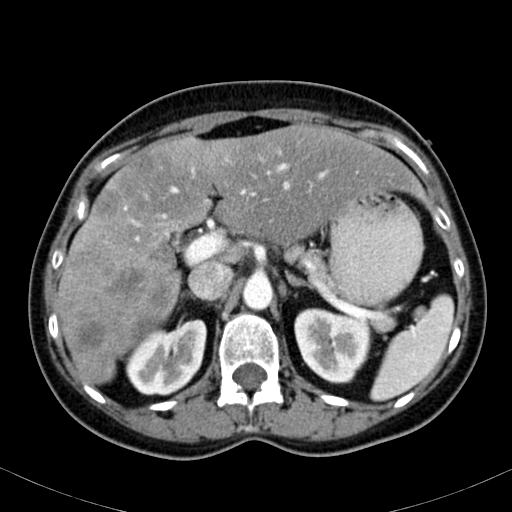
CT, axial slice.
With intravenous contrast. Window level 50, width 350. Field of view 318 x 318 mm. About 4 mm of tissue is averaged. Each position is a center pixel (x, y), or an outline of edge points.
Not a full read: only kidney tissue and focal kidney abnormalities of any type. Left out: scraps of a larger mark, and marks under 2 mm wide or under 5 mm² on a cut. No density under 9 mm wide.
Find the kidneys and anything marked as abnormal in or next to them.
Right kidney tissue: outline (193, 320) (202, 320) (206, 326) (206, 346) (204, 346) (202, 363) (190, 382) (170, 395) (145, 395) (135, 388) (126, 372) (126, 366) (131, 356) (142, 344) (153, 335) (159, 332) (168, 333) (176, 327), cut through its upper third. Left kidney tissue: outline (312, 309) (323, 310) (333, 315) (353, 317) (364, 323) (370, 331) (370, 343) (364, 361) (347, 383) (334, 383) (328, 381) (309, 367) (304, 360) (295, 335) (295, 321) (302, 312), cut through its upper third.
No focal abnormality is marked in either kidney on this image.